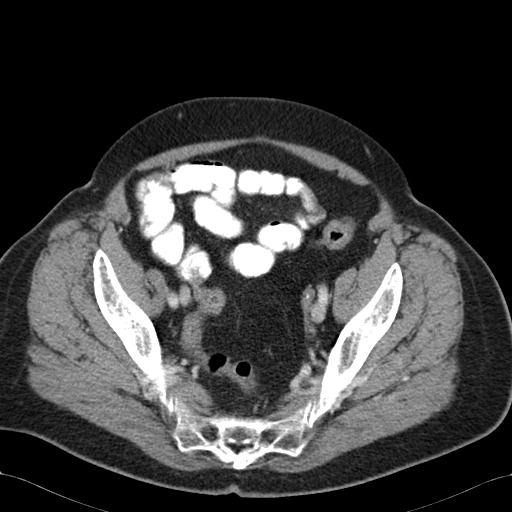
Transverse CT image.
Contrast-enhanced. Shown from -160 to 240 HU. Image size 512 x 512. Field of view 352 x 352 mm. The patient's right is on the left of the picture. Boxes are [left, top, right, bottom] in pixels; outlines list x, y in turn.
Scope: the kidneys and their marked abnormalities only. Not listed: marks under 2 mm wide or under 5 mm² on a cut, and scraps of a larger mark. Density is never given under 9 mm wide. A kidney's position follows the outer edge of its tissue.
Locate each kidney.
The slice lies below the level of the kidney, by about 11 cm; no kidney tissue is cut.
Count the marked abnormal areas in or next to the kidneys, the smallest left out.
None.